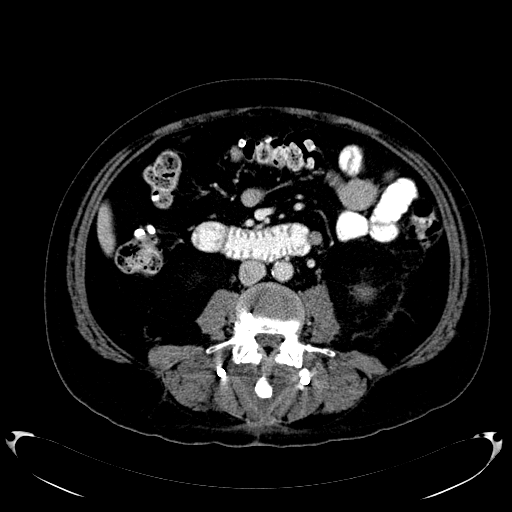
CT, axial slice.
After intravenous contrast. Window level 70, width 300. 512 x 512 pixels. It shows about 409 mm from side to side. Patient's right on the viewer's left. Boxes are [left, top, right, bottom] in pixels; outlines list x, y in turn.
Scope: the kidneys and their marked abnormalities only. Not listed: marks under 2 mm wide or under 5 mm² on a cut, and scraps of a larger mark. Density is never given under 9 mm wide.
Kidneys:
This cut lies at the very end of the right kidney. No left kidney tissue is outlined on this cut, only the focal abnormality.
Focal abnormality of the left kidney, 17 by 12 mm, at [353, 284, 377, 301].